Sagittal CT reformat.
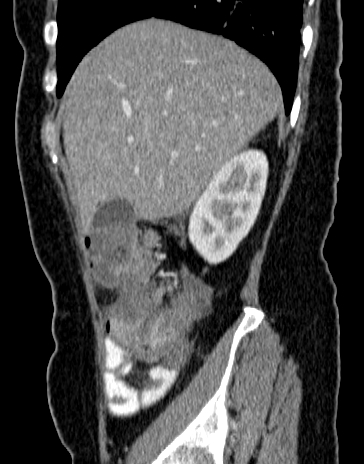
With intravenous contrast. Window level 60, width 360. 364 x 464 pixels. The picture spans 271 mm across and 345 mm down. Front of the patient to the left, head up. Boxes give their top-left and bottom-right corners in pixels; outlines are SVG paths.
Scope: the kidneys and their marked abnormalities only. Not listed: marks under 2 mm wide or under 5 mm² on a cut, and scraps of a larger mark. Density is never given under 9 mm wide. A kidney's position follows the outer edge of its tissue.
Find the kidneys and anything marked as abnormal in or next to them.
Right kidney tissue: outline M250 149L263 153L268 161L267 181L265 183L264 197L261 201L259 213L248 234L239 243V245L229 258H226L222 262H208L198 252L190 239L189 220L192 216L193 208L197 203V198L202 195L208 183L212 180L213 175L227 161L240 153H243Z.
No abnormality is recorded in the right kidney on this cut.